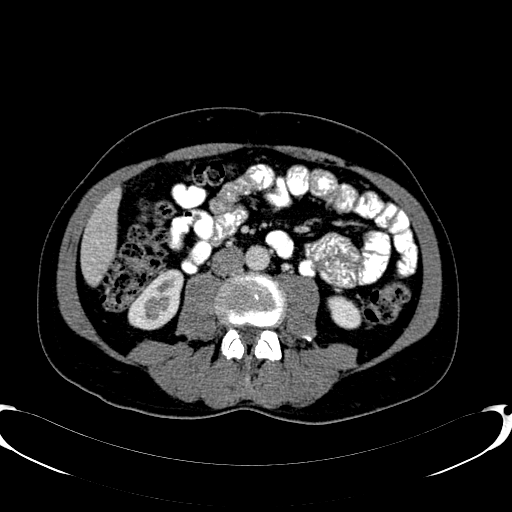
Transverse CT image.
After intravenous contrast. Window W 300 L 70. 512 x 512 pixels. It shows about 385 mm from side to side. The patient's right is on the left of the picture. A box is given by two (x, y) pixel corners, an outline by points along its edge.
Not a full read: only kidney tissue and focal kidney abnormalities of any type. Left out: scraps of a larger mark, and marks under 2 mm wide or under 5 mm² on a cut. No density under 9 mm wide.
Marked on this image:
Right kidney tissue: outline (169, 270) (181, 271) (179, 273) (183, 278) (183, 285) (180, 291) (180, 304) (178, 310) (174, 316) (160, 326) (150, 330) (137, 328) (130, 322) (129, 319) (129, 313) (132, 305) (154, 279) (165, 274), cut through its lower third. Left kidney tissue: outline (334, 296) (341, 297) (343, 299) (347, 299) (358, 308) (361, 314) (361, 323) (356, 328) (345, 329) (338, 325) (334, 321) (332, 316) (332, 310) (328, 303) (328, 299); the slice crosses its lower third.
No focal abnormality is marked in either kidney on this image.